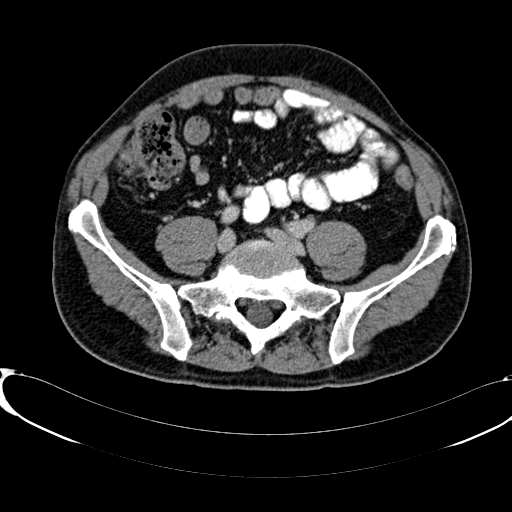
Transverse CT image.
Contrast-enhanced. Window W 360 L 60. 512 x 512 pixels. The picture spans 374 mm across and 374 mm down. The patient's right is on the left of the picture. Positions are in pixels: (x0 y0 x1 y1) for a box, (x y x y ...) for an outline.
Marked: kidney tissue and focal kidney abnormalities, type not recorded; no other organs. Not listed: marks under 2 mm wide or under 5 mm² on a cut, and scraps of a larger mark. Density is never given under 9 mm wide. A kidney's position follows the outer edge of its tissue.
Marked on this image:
The slice lies below the level of the kidneys, by roughly 7 cm; no kidney tissue is cut.